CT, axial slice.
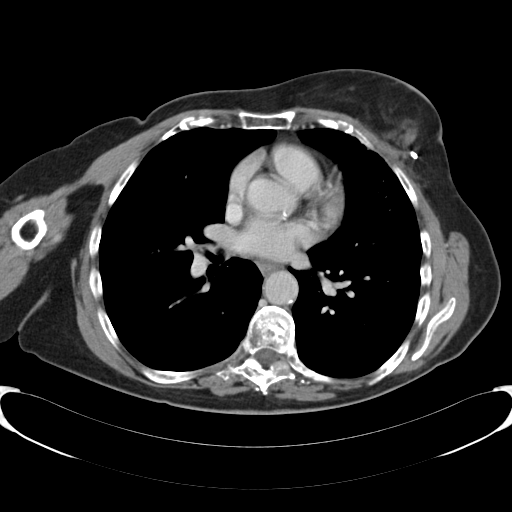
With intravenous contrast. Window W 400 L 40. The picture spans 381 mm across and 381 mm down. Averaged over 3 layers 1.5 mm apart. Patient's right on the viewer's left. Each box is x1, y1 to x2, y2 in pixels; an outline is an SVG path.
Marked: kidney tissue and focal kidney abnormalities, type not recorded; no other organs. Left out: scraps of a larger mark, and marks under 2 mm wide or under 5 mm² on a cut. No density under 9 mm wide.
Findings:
This slice is about 8 cm above the level of the kidneys and shows no kidney.